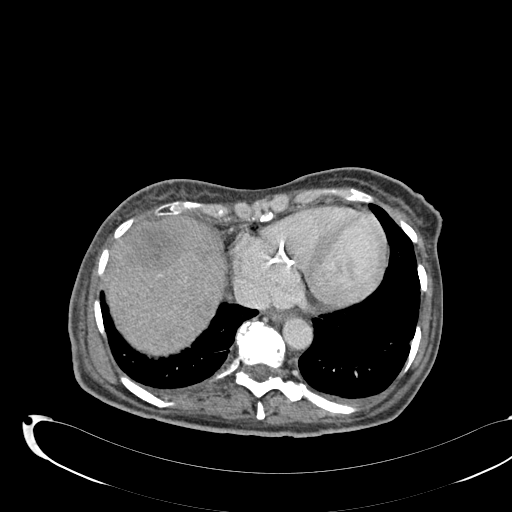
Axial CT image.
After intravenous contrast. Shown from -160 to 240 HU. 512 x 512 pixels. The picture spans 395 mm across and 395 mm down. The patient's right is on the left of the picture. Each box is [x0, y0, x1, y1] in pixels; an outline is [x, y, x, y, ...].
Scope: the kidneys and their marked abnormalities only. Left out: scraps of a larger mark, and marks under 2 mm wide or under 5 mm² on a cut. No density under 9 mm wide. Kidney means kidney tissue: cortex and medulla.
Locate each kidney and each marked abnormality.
This slice is roughly 4 cm above the level of the kidneys and shows no kidney.